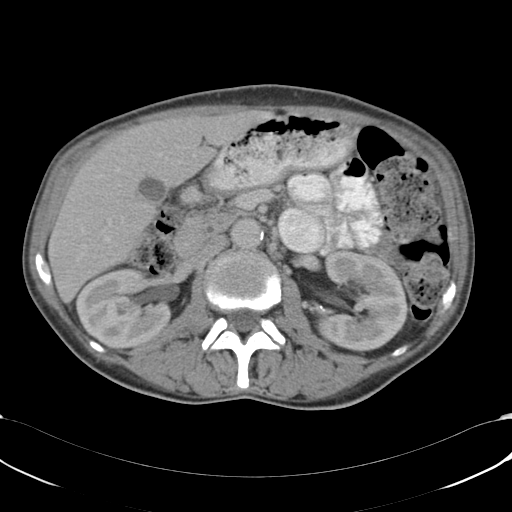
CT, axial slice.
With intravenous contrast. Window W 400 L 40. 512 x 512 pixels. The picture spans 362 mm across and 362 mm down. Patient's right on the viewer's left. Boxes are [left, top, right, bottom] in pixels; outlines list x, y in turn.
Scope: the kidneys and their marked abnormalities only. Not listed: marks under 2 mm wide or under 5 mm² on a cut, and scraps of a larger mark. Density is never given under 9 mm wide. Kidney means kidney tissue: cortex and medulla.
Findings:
Right kidney [74, 268, 173, 350]; the slice crosses its middle third. Left kidney tissue: [315, 249, 410, 353], at the level of its middle third.
[{"finding": "focal lesion", "kidney": "right", "notes": "seen only at its margin on this cut", "location": "[110, 328, 116, 334]"},
{"finding": "focal lesion", "kidney": "right", "size": "0.6 x 0.4 cm", "location": "[116, 309, 127, 317]"}]